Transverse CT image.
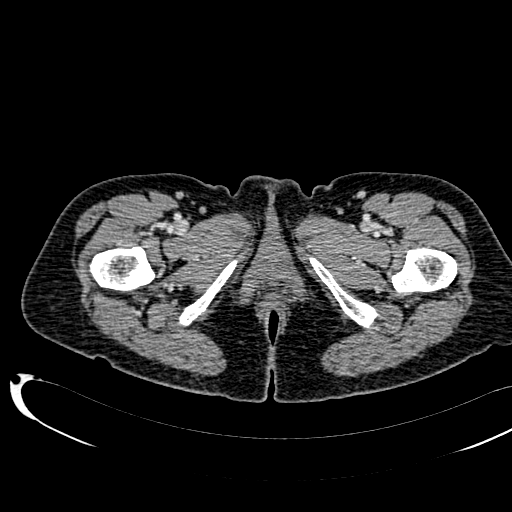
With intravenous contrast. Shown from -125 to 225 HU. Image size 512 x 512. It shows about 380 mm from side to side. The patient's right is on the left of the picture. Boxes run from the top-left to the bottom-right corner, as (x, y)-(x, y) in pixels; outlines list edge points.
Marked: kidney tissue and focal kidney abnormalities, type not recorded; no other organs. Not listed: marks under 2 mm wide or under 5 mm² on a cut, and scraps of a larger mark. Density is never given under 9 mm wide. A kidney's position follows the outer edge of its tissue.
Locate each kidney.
No kidney is on this slice, which lies roughly 22 cm below the level of the kidneys.
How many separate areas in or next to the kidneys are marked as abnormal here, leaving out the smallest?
None.